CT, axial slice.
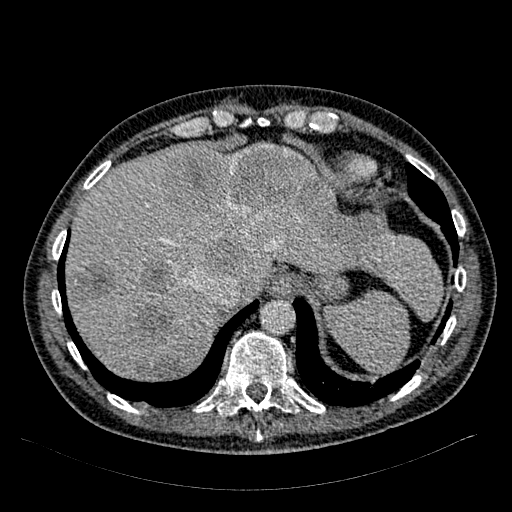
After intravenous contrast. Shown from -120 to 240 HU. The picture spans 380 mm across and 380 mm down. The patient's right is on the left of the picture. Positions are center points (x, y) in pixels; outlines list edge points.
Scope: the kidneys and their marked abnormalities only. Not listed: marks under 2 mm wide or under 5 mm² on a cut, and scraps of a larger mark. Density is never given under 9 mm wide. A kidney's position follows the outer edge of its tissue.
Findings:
This slice is about 3 cm above the level of the kidneys and shows no kidney.